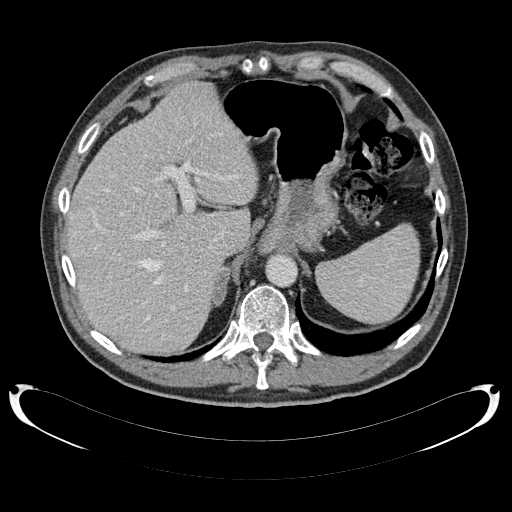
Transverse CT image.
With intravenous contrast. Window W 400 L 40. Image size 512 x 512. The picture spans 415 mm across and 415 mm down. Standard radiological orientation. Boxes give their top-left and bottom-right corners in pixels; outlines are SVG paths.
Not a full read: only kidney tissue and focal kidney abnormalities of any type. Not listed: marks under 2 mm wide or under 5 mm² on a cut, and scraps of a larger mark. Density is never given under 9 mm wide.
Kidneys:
No kidney is on this slice, which lies roughly 3 cm above the level of the kidneys.